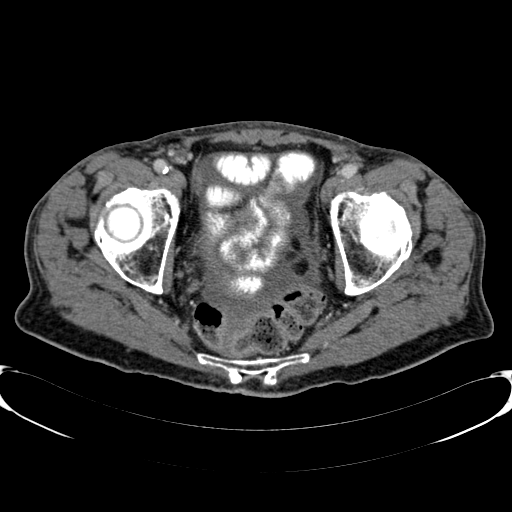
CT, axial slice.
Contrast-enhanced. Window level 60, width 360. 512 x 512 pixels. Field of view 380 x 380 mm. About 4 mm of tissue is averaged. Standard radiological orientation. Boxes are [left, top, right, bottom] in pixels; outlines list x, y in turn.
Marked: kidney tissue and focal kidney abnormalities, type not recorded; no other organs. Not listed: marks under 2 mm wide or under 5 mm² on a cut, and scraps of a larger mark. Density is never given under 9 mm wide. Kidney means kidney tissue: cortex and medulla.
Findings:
This slice is roughly 17 cm below the level of the kidneys and shows no kidney.